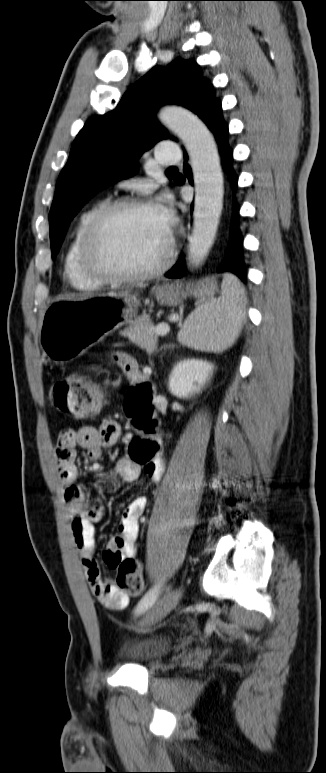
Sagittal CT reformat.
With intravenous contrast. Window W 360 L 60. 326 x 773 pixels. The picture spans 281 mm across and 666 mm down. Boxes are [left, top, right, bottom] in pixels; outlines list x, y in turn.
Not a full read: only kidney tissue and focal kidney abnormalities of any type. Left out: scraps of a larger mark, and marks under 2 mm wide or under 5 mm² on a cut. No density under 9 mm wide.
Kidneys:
The left renal parenchyma is at [166, 356, 215, 401].
[{"finding": "lesion", "kidney": "left", "notes": "seen only at its margin on this cut", "location": "[192, 380, 199, 386]"}]